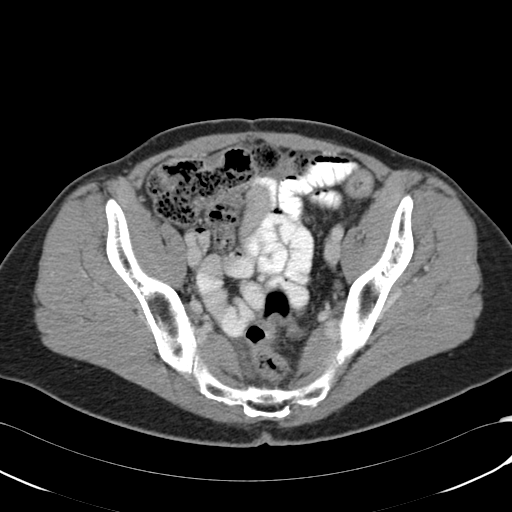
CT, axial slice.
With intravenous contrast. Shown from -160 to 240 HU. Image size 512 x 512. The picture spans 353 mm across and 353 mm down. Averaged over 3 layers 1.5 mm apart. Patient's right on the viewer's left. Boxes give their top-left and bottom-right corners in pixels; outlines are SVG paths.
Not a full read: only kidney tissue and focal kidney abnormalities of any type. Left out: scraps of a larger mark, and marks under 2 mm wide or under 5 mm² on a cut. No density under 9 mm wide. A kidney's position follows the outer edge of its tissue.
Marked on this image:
No kidney is on this slice, which lies roughly 11 cm below the level of the kidneys.